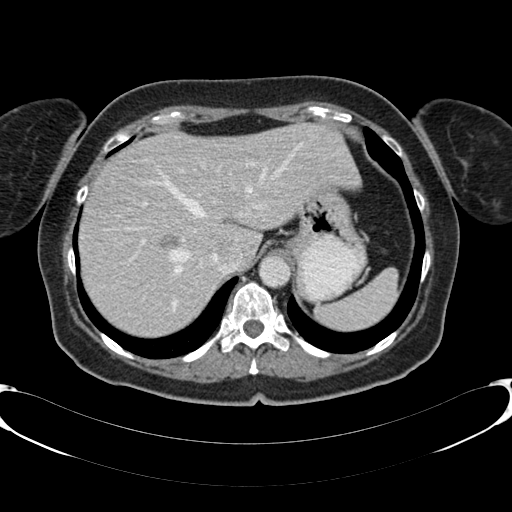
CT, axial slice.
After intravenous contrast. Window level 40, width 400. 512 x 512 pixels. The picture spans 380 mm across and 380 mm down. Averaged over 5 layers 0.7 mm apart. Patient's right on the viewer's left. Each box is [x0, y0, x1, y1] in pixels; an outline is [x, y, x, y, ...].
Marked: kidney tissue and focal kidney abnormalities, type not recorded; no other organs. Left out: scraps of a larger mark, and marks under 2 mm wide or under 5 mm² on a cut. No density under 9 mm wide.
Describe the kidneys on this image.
The slice lies above the level of the kidney, by roughly 4 cm; no kidney tissue is cut.